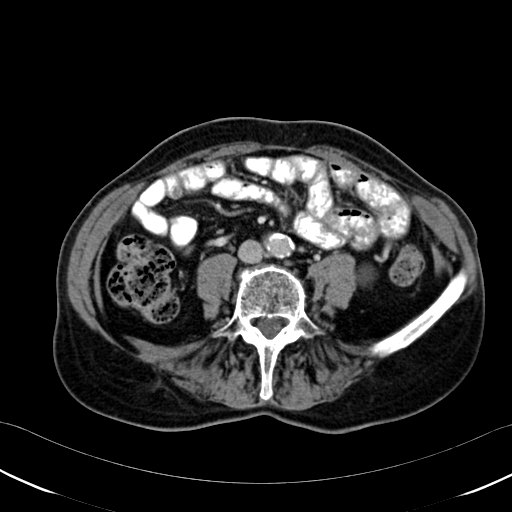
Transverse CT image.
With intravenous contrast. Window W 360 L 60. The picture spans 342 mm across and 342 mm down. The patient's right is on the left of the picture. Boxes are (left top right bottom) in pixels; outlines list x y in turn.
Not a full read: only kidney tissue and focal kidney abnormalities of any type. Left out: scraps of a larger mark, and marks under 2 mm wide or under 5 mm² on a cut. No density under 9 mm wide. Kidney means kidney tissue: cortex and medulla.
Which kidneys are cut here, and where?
The right kidney is not seen on this cut. No left kidney tissue is outlined on this cut, only the lesion.
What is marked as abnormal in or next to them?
- 1.6 x 1.3 cm lesion of the left kidney, at (355 262 376 287).